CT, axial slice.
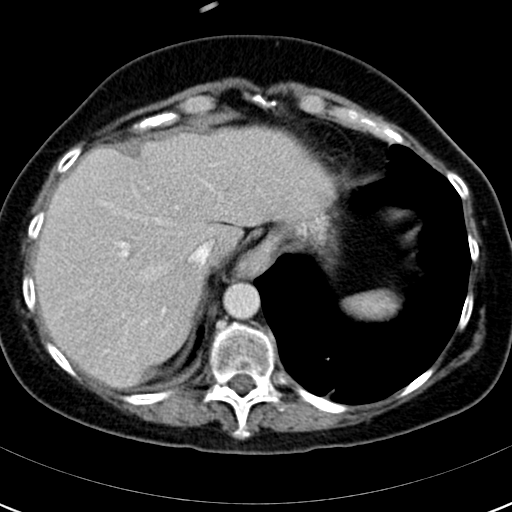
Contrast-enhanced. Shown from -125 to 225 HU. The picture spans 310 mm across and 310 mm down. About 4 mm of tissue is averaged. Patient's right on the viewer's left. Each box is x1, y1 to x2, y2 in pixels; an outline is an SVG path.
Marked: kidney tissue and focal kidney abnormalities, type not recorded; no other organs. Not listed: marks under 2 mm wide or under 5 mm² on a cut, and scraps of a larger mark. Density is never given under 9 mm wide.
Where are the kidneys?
No kidney is on this slice, which lies about 3 cm above the level of the kidneys.
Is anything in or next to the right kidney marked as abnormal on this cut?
No.
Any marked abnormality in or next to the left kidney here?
No.